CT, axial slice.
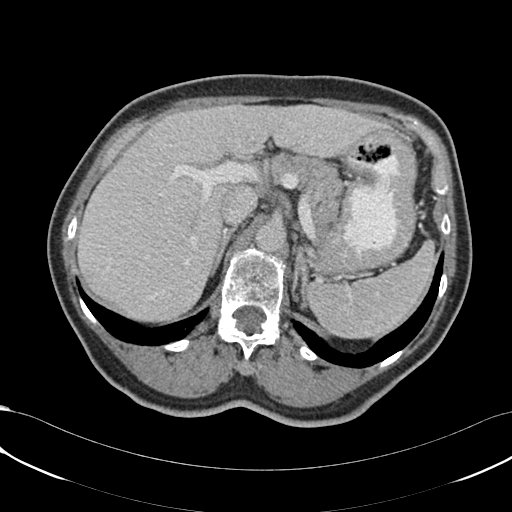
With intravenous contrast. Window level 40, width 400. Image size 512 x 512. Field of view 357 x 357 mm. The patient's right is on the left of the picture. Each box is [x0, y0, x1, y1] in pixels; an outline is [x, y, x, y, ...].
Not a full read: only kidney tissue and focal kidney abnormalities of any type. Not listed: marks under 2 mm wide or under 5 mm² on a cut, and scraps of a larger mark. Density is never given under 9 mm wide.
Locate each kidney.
This slice is less than 3 cm above the level of the kidneys and shows no kidney.
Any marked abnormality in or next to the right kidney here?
No.
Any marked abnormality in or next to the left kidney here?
No.